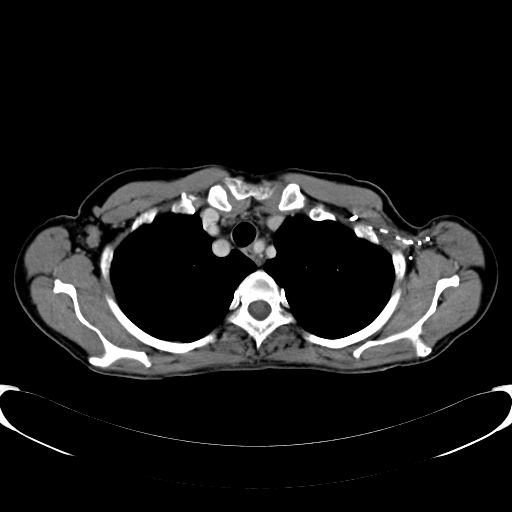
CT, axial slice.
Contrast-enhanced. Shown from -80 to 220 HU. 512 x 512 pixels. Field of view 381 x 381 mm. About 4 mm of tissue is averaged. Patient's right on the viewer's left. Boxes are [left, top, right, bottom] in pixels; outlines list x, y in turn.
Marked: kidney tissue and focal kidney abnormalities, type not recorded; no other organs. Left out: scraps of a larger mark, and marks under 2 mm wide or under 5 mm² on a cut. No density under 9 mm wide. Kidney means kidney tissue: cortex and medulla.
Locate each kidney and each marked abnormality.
This slice is roughly 21 cm above the level of the kidneys and shows no kidney.